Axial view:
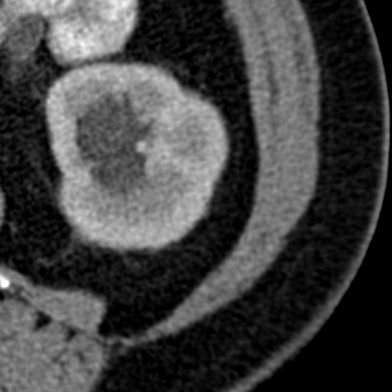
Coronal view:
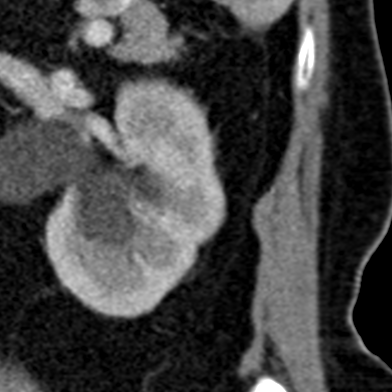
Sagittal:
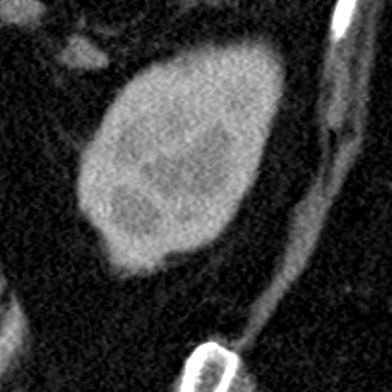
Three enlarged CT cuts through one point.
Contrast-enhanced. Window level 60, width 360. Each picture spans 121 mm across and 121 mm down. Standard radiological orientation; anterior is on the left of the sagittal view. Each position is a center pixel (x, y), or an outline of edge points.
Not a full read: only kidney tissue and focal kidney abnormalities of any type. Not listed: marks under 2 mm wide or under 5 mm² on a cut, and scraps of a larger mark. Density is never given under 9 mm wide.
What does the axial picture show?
Left kidney tissue: outline (102, 63) (147, 65) (158, 69) (179, 87) (184, 96) (215, 109) (226, 123) (226, 128) (229, 130) (227, 163) (209, 193) (209, 201) (205, 214) (183, 238) (151, 248) (135, 248) (133, 250) (116, 248) (93, 241) (79, 233) (75, 224) (62, 211) (62, 195) (66, 183) (57, 155) (52, 148) (47, 119) (48, 94) (50, 89) (62, 76) (65, 77) (70, 72) (88, 65) (99, 65).
No focal abnormality is marked in the left kidney on this image.
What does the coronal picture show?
Left kidney tissue: outline (153, 78) (171, 83) (193, 99) (202, 109) (215, 138) (214, 172) (225, 195) (225, 219) (218, 229) (201, 242) (185, 272) (157, 305) (141, 318) (124, 318) (90, 308) (57, 273) (56, 267) (47, 253) (47, 223) (58, 204) (72, 199) (75, 202) (77, 220) (92, 238) (117, 243) (127, 241) (135, 233) (138, 225) (133, 212) (135, 204) (154, 198) (159, 194) (159, 191) (146, 170) (135, 163) (136, 156) (130, 151) (121, 131) (117, 106) (120, 97) (128, 88) (141, 81).
No lesion is recorded in the left kidney on this cut.
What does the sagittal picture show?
Left kidney tissue: outline (221, 48) (263, 49) (267, 51) (271, 55) (272, 63) (279, 77) (277, 107) (271, 117) (268, 132) (264, 138) (256, 173) (246, 190) (240, 208) (235, 216) (212, 238) (188, 252) (171, 257) (157, 268) (147, 269) (129, 266) (108, 251) (105, 247) (109, 239) (108, 235) (102, 229) (97, 219) (84, 207) (84, 202) (87, 199) (82, 186) (86, 165) (85, 158) (91, 150) (93, 141) (100, 131) (111, 106) (136, 78) (154, 68) (170, 63) (189, 52) (201, 49).
No lesion is recorded in the left kidney on this cut.